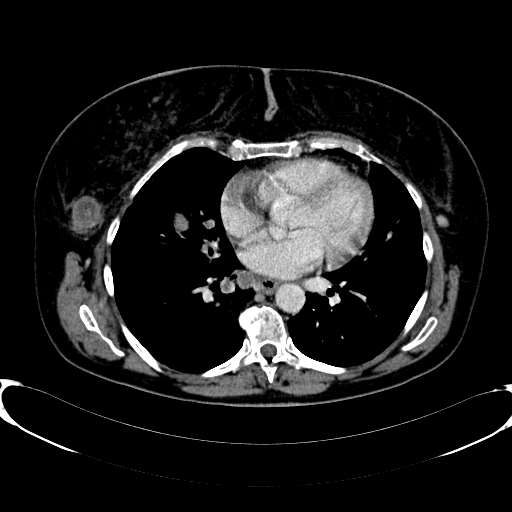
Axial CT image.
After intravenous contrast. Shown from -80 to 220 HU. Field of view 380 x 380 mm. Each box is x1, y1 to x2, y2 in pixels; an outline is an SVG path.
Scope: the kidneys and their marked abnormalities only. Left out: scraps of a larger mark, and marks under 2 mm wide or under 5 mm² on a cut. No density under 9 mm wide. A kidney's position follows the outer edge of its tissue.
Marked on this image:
No kidney is on this slice, which lies about 8 cm above the level of the kidneys.